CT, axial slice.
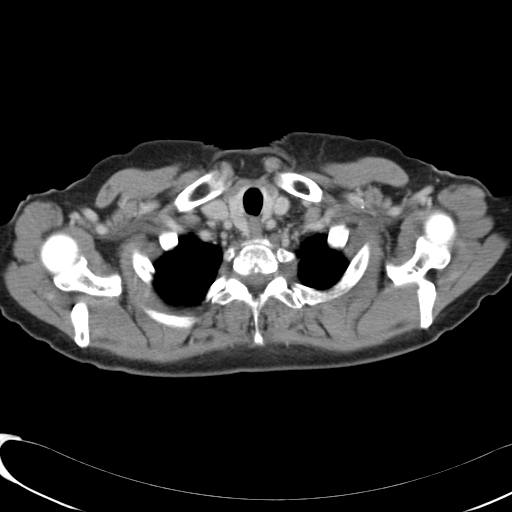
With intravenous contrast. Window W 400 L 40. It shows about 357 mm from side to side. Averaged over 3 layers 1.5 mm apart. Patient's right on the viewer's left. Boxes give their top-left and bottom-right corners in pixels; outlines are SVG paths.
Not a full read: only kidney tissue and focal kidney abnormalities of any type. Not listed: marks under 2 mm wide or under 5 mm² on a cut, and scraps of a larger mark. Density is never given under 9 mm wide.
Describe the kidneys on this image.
The slice lies above the level of the kidneys, by about 25 cm; no kidney tissue is cut.